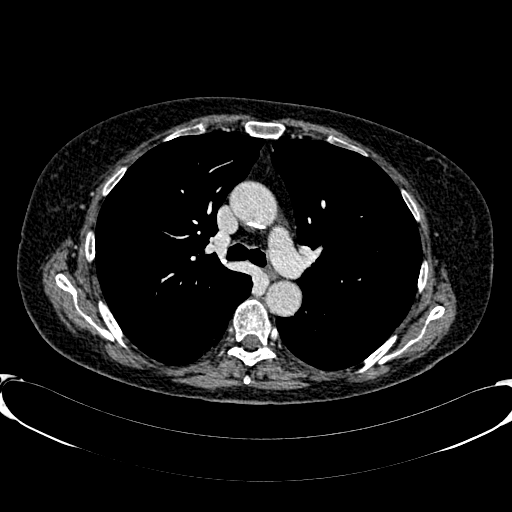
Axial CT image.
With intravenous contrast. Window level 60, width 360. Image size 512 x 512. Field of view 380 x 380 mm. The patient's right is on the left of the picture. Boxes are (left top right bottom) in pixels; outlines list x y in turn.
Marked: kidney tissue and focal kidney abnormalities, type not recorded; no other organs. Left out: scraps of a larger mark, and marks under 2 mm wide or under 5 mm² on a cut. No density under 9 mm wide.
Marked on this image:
This slice is roughly 20 cm above the level of the kidney and shows no kidney.